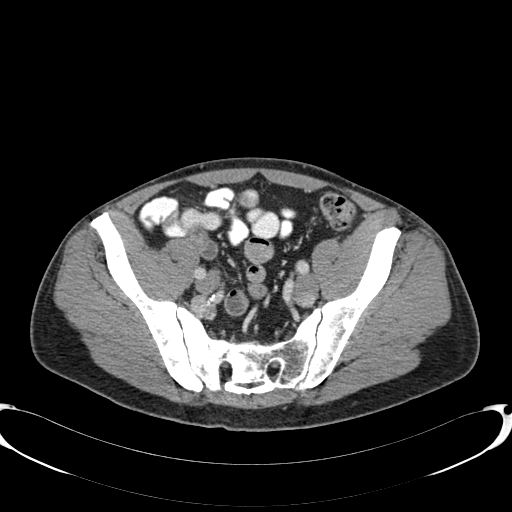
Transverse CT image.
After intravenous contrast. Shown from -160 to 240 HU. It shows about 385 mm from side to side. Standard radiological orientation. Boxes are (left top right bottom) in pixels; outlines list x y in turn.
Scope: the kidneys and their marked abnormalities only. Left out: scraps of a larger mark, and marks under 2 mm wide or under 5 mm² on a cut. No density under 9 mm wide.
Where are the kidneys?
No kidney is on this slice, which lies roughly 9 cm below the level of the kidneys.
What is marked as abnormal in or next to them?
None.